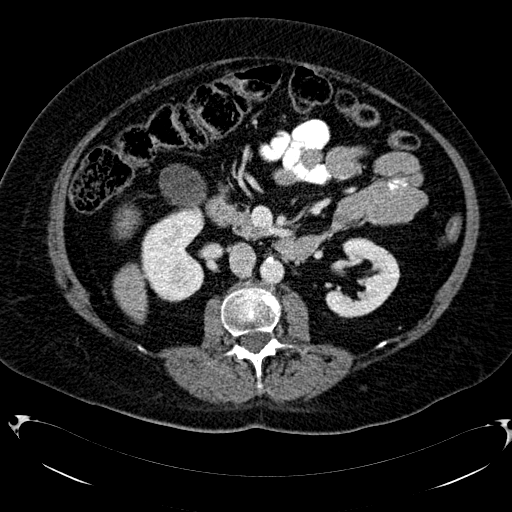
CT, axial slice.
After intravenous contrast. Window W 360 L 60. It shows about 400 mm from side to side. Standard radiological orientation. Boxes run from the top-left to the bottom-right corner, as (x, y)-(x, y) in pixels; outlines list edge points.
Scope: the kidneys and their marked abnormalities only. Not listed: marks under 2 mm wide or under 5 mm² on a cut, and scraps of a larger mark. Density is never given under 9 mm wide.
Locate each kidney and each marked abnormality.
Right kidney tissue: (141, 208)-(206, 302). Left kidney tissue: (324, 237)-(401, 319), at the level of its mid portion.
No focal lesion is recorded in either kidney on this cut.